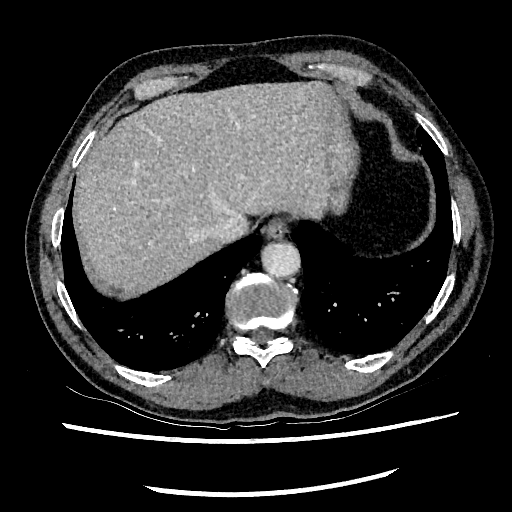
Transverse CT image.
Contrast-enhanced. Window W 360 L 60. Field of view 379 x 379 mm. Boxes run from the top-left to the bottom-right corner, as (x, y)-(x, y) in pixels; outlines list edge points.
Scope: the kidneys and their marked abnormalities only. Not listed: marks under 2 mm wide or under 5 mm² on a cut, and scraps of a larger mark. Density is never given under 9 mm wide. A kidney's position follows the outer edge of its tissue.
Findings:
No kidney is on this slice, which lies roughly 5 cm above the level of the kidneys.